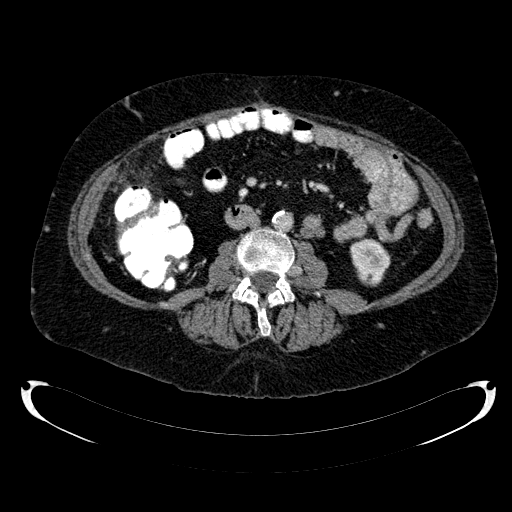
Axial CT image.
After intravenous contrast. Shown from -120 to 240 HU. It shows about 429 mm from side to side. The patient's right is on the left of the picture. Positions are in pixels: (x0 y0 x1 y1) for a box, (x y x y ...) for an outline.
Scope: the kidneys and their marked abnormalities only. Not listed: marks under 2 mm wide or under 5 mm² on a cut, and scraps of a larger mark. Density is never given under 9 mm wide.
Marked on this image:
No right kidney on this image. The left renal parenchyma is at (349 237 392 287), cut through its lower third.
Abnormality of the left kidney, posterior part, 8 mm, at (366 273 375 284); drawn on only a few slices.